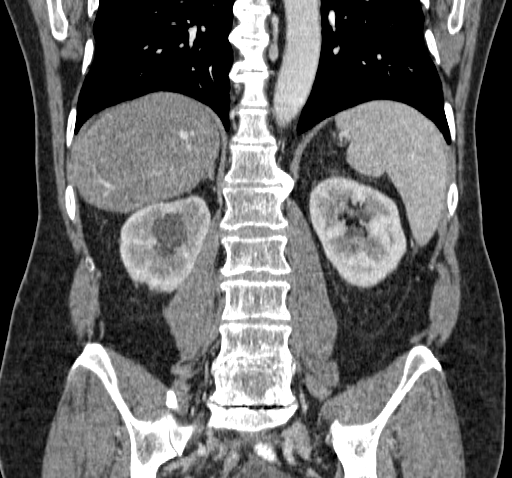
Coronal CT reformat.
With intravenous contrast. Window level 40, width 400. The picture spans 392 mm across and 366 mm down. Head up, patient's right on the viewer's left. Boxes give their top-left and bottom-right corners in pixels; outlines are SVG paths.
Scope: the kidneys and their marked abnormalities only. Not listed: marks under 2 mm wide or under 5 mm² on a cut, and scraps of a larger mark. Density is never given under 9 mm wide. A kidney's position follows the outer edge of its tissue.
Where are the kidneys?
Right kidney tissue: x1=119 y1=193 x2=212 y2=294. Left kidney x1=309 y1=172 x2=408 y2=290.
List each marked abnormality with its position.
No focal lesion is recorded in the left kidney on this cut.